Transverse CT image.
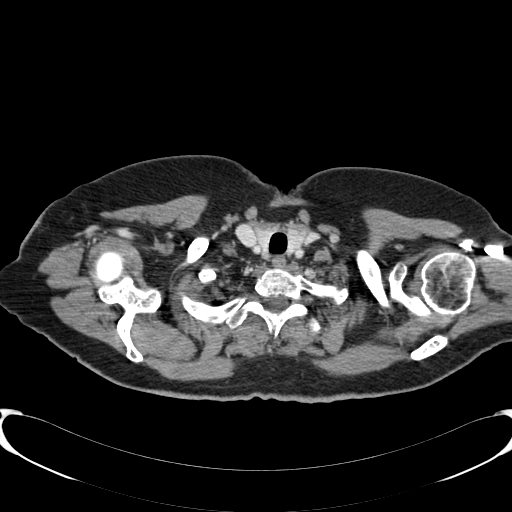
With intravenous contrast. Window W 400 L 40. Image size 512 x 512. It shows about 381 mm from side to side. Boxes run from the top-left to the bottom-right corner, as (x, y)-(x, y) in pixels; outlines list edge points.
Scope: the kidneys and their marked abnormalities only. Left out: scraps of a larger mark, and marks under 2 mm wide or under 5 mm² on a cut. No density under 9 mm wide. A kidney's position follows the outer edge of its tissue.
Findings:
No kidney is on this slice, which lies about 28 cm above the level of the kidneys.